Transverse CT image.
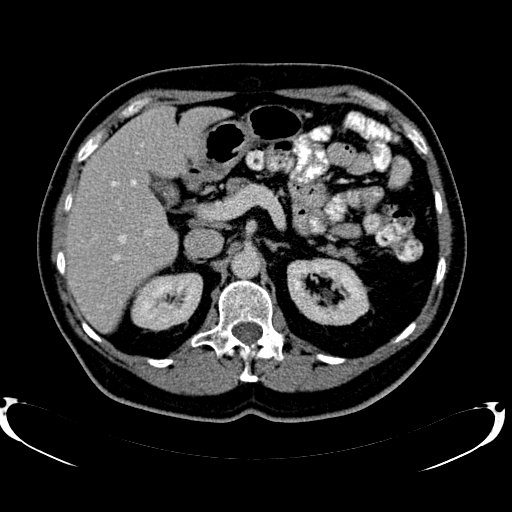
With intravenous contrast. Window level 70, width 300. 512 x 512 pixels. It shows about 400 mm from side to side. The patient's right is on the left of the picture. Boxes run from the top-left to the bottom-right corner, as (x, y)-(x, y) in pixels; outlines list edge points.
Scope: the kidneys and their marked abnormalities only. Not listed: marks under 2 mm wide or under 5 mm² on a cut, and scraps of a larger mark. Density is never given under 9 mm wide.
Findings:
Right kidney (130, 273)-(205, 332); the slice crosses its upper third. The left renal parenchyma is at (286, 257)-(370, 327).
No focal abnormality is recorded in either kidney on this cut.